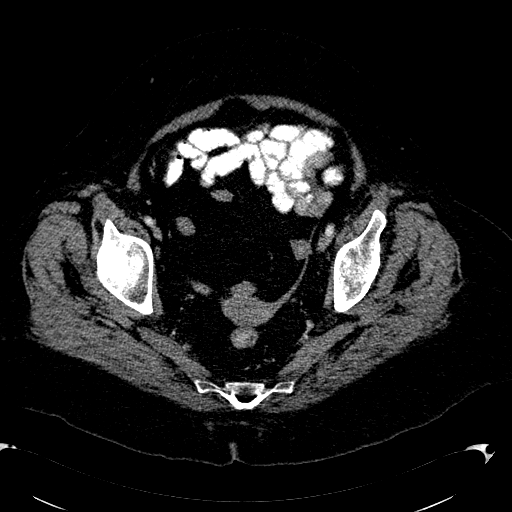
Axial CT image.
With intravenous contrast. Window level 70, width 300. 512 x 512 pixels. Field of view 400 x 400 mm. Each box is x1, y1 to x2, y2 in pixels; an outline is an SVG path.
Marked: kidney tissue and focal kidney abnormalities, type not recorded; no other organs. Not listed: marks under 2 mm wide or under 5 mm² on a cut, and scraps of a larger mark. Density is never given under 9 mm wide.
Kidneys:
No kidney is on this slice, which lies roughly 14 cm below the level of the kidneys.